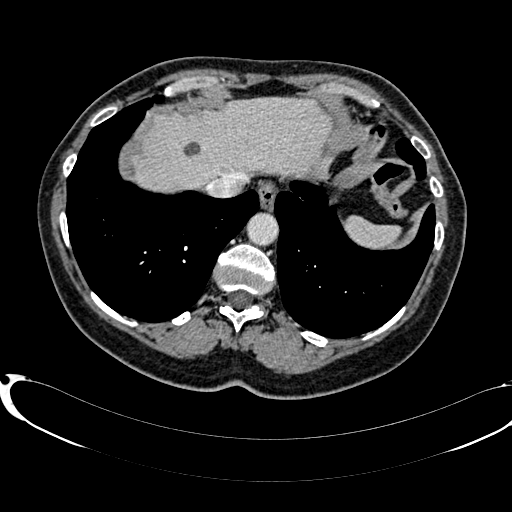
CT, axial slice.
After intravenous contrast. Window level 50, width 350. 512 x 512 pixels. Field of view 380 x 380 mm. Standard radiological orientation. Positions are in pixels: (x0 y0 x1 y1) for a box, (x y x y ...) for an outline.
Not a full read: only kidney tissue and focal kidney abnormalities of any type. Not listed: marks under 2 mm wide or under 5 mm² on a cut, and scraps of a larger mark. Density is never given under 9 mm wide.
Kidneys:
No kidney is on this slice, which lies roughly 6 cm above the level of the kidneys.